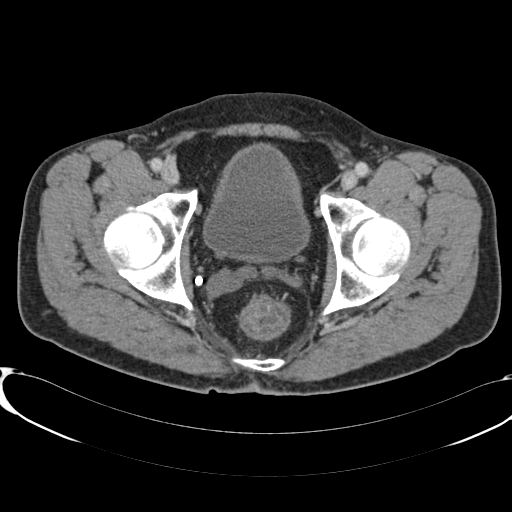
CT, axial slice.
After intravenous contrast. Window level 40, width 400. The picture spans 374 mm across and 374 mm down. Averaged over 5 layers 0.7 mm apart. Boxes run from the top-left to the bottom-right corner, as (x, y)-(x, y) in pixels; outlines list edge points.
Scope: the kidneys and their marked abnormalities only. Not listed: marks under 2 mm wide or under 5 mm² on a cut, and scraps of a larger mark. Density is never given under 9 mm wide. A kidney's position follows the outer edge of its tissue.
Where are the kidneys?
No kidney is on this slice, which lies roughly 18 cm below the level of the kidneys.
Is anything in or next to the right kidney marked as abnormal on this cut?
No.
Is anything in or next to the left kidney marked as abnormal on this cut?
No.